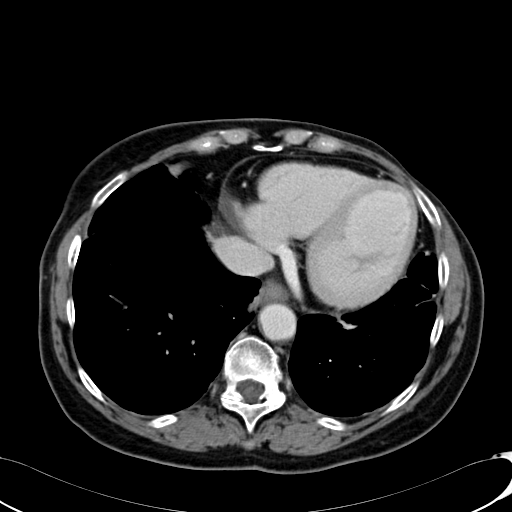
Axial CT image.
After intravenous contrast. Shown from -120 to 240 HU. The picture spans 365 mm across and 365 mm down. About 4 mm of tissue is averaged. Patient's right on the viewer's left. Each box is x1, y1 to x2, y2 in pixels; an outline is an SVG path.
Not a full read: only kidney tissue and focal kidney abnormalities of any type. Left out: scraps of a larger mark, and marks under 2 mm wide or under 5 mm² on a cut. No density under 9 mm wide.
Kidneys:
The slice lies above the level of the kidneys, by about 4 cm; no kidney tissue is cut.